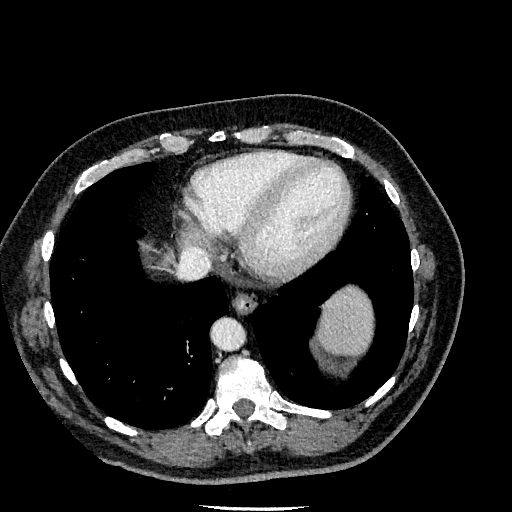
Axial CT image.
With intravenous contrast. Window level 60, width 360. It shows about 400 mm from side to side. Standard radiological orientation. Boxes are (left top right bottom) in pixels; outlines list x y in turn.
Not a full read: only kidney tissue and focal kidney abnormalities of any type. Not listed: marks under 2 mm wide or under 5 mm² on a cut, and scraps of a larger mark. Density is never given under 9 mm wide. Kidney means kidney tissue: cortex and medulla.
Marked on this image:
The slice lies above the level of the kidney, by about 4 cm; no kidney tissue is cut.